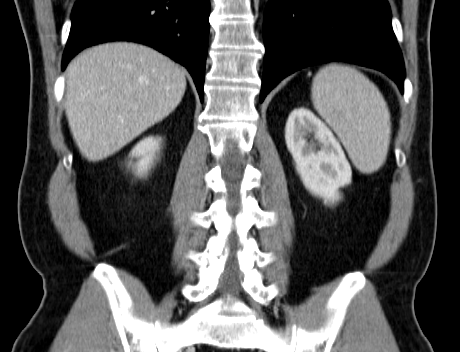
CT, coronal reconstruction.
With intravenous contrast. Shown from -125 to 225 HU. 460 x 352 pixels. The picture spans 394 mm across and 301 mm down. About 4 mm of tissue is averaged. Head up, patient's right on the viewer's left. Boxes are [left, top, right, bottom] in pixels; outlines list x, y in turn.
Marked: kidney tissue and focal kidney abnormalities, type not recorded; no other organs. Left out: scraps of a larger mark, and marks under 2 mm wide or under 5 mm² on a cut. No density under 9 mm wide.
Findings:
Right kidney tissue: [130, 137, 163, 177]. Left kidney tissue: [284, 105, 354, 204].
No focal abnormality is marked in either kidney on this image.